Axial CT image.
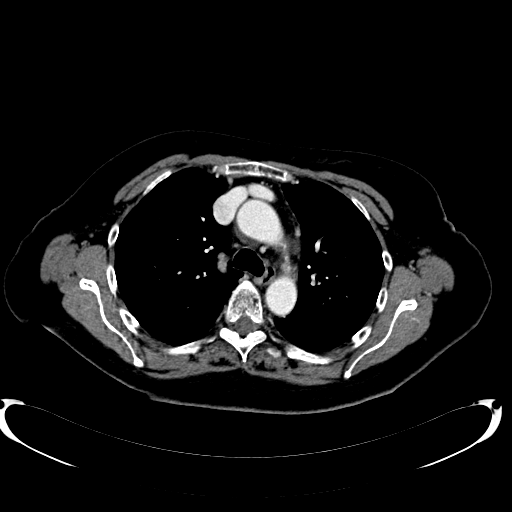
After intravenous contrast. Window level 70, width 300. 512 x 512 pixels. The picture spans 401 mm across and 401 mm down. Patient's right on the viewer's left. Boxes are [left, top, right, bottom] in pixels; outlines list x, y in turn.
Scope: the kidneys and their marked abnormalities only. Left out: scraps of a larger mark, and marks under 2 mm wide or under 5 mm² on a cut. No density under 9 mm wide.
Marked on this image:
This slice is roughly 17 cm above the level of the kidneys and shows no kidney.